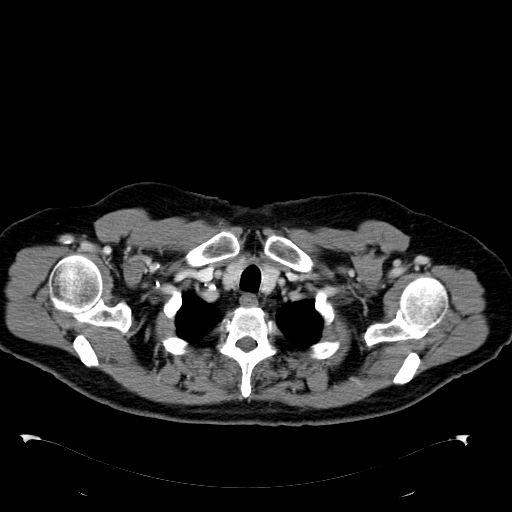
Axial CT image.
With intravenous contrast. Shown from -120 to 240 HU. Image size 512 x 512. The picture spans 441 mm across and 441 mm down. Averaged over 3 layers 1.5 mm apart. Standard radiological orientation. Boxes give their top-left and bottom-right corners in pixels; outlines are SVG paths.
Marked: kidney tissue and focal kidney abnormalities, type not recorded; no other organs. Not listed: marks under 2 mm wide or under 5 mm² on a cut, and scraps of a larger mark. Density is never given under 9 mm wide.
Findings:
No kidney is on this slice, which lies about 23 cm above the level of the kidneys.